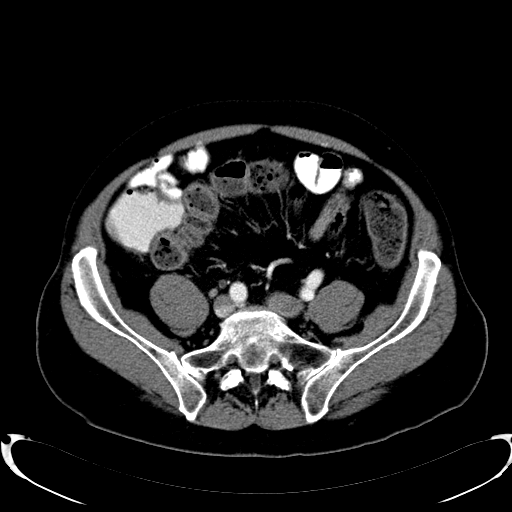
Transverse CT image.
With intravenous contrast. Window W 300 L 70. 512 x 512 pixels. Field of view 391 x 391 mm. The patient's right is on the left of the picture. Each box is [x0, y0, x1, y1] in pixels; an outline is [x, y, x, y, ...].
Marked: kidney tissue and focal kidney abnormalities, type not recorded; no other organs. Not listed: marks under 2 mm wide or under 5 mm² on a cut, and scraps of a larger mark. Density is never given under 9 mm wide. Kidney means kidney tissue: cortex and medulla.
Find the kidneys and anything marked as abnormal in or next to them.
This slice is roughly 6 cm below the level of the kidney and shows no kidney.